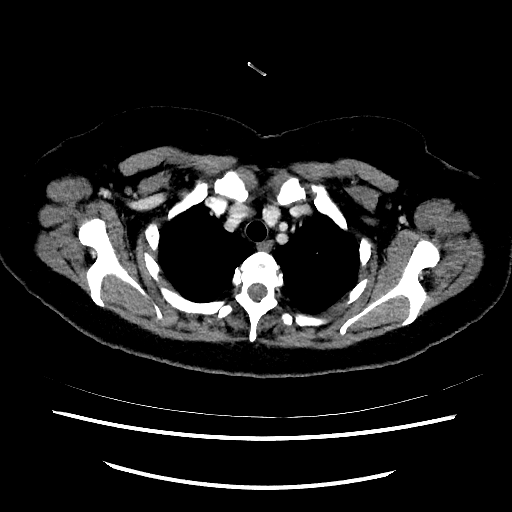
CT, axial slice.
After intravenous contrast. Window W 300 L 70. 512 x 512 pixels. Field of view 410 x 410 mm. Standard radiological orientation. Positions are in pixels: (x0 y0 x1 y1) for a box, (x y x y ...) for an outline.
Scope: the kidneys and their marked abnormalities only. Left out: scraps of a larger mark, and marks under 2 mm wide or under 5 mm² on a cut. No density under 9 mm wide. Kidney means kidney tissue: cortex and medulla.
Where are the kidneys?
The slice lies above the level of the kidneys, by roughly 22 cm; no kidney tissue is cut.
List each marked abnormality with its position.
None.